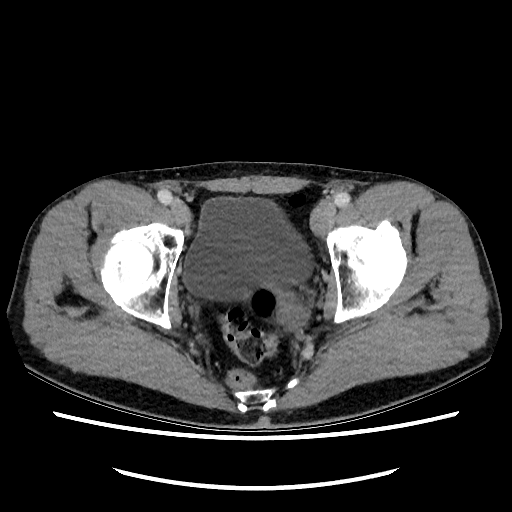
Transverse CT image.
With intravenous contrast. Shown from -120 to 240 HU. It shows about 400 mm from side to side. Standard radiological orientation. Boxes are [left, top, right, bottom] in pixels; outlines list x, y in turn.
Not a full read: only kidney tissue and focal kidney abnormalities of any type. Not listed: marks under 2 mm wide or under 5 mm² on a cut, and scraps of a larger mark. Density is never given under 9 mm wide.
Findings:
No kidney is on this slice, which lies roughly 18 cm below the level of the kidneys.